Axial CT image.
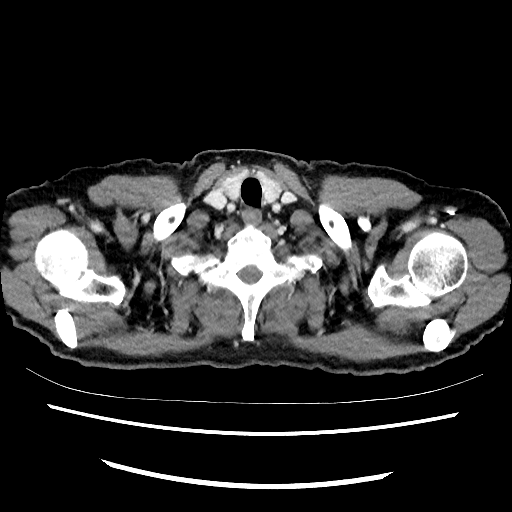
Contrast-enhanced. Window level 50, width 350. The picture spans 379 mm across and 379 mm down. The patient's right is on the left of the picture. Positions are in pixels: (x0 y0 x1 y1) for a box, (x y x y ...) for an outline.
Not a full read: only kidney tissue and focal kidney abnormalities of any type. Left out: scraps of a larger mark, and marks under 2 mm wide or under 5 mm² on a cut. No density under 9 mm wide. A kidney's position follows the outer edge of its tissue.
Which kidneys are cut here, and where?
No kidney is on this slice, which lies about 29 cm above the level of the kidneys.
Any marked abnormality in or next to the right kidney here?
No.
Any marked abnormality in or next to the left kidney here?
No.